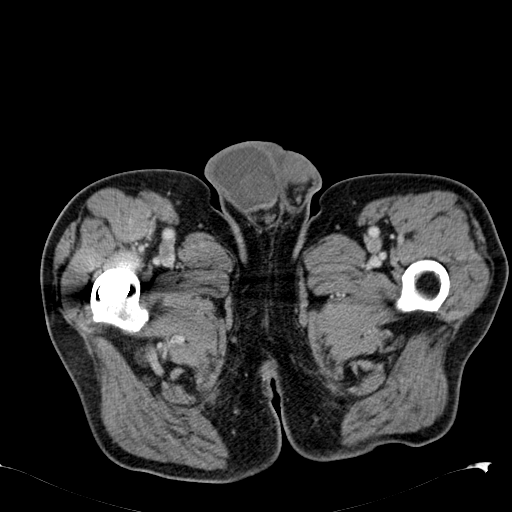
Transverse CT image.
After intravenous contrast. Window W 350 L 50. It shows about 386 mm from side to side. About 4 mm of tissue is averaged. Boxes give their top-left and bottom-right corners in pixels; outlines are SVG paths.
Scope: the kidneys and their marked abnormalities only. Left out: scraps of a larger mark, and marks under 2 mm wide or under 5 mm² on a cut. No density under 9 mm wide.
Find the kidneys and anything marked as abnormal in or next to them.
This slice is roughly 22 cm below the level of the kidney and shows no kidney.